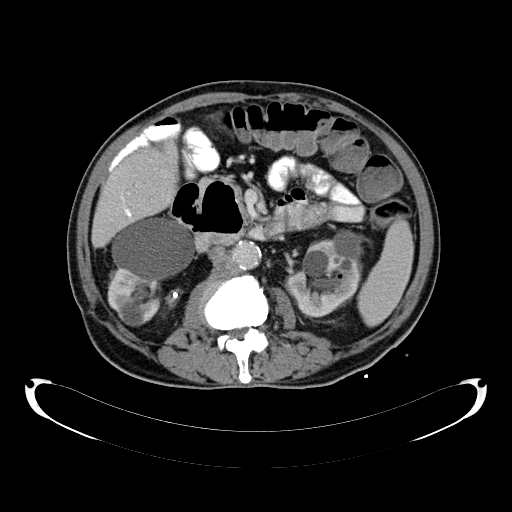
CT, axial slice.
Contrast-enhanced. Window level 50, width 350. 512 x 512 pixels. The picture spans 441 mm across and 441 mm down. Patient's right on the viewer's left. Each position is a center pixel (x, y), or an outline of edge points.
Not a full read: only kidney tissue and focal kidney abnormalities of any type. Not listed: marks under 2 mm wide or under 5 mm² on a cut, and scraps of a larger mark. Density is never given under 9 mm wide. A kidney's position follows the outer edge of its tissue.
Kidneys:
Right kidney tissue: in two parts, outline (119, 268) (142, 279) (158, 280) (156, 285) (157, 294) (155, 296) (150, 293) (151, 290) (149, 285) (149, 287) (147, 285) (138, 286) (132, 293) (133, 302) (127, 303) (121, 307) (120, 310) (122, 317) (113, 308) (110, 307) (107, 302) (108, 287) (114, 282) (115, 275) and outline (155, 297) (158, 300) (159, 303) (158, 312) (155, 316) (147, 322) (143, 322) (143, 316) (138, 305) (140, 303) (146, 303). Left kidney tissue: outline (316, 239) (334, 240) (335, 251) (338, 255) (344, 258) (341, 265) (341, 267) (344, 270) (349, 270) (352, 267) (351, 259) (359, 259) (362, 267) (362, 282) (357, 292) (342, 302) (335, 311) (322, 317) (312, 317) (301, 313) (297, 308) (295, 300) (285, 291) (285, 279) (289, 275) (299, 271) (304, 272) (306, 275) (308, 281) (308, 290) (310, 292) (315, 291) (319, 294) (321, 294) (327, 290) (331, 291) (334, 287) (333, 277) (330, 277) (325, 274) (328, 266) (327, 256) (323, 251) (313, 250) (307, 252) (309, 245).
- Lesion of the right kidney, 1.5 x 0.7 cm, at center (113, 277).
- 7.2 x 5.4 cm lesion of the right kidney, outline (154, 217) (169, 218) (184, 225) (193, 237) (194, 254) (190, 264) (174, 276) (157, 280) (145, 280) (138, 278) (125, 270) (120, 269) (115, 264) (112, 257) (112, 243) (113, 239) (131, 224) (143, 219); about 15 HU inside, close to water in density, darker than the nearby kidney tissue (about 85 HU).
- 2.3 x 1.8 cm lesion of the right kidney, posterior part, at center (131, 314); about 10 HU inside, close to water in density.
- The left kidney has a lesion of 2.5 x 2.3 cm, anterior part, at center (315, 264); attenuation near 5 HU, close to water in density, lower than the kidney tissue beside it (about 90 HU).
- 0.6 x 0.5 cm lesion of the left kidney, at center (336, 260).
- 3.4 x 2.4 cm lesion of the left kidney, anterolateral part, at center (348, 250); average density 15 HU, close to water in density.